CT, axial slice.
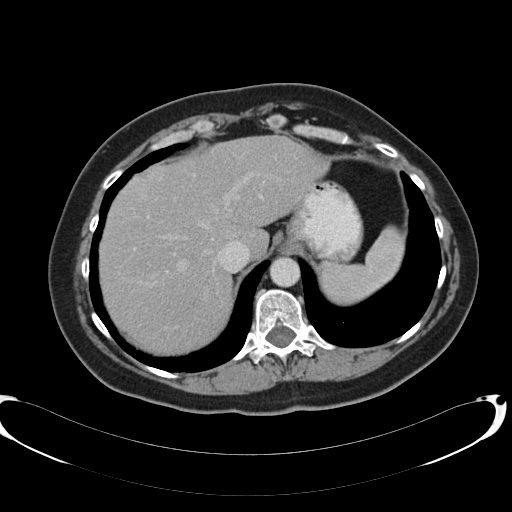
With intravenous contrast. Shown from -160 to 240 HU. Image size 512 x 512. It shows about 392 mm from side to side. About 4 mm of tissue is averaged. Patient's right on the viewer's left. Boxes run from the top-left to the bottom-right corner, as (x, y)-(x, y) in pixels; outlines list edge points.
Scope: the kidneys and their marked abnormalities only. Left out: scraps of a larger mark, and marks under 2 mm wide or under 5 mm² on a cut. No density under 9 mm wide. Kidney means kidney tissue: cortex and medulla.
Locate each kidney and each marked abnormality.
No kidney is on this slice, which lies less than 3 cm above the level of the kidneys.